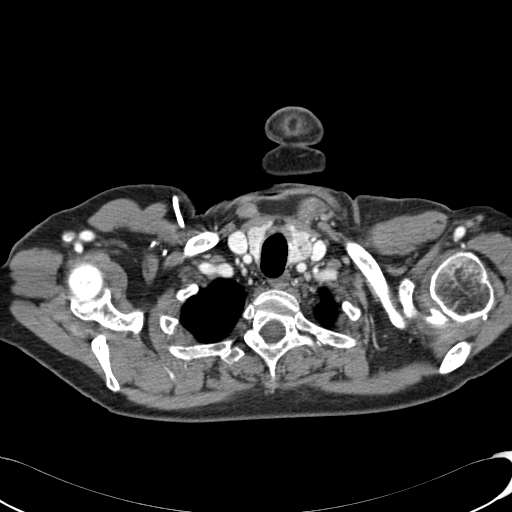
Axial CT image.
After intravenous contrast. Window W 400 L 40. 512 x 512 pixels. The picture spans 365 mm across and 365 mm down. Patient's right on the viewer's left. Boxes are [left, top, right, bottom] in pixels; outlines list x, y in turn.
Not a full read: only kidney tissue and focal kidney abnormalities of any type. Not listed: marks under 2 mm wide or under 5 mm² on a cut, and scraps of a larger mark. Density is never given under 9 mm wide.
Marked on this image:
No kidney is on this slice, which lies about 23 cm above the level of the kidneys.